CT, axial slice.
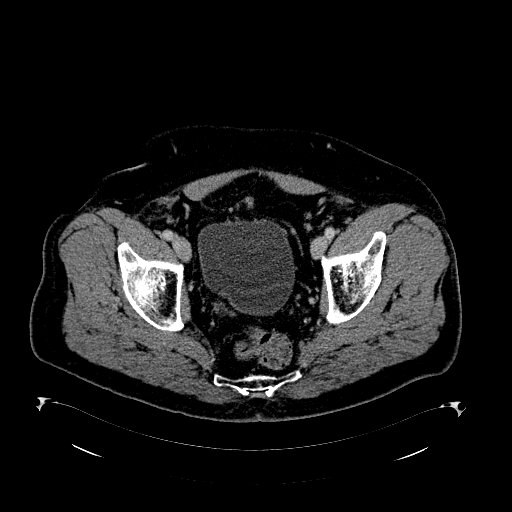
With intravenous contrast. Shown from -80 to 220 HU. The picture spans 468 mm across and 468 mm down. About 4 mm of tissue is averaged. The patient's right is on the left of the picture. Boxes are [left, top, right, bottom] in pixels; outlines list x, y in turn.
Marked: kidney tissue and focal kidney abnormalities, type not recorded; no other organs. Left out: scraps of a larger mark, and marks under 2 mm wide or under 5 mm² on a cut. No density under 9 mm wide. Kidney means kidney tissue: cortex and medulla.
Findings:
The slice lies below the level of the kidneys, by about 18 cm; no kidney tissue is cut.